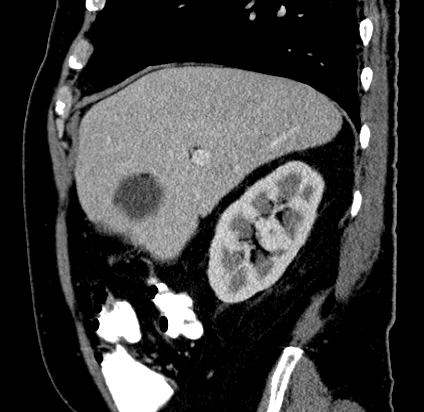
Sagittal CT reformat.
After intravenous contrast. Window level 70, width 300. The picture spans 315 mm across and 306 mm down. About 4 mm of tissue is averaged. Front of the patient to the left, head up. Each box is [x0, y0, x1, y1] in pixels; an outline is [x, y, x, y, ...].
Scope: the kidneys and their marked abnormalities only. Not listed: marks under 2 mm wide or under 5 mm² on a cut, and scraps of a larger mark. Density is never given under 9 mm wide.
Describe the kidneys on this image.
Right kidney tissue: [206, 159, 326, 305].
No focal abnormality is marked in the right kidney on this image.